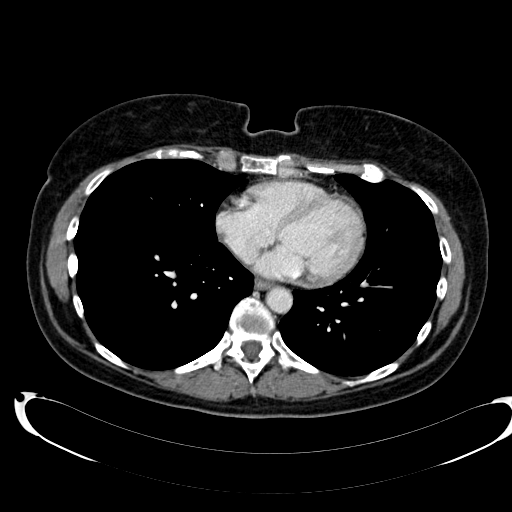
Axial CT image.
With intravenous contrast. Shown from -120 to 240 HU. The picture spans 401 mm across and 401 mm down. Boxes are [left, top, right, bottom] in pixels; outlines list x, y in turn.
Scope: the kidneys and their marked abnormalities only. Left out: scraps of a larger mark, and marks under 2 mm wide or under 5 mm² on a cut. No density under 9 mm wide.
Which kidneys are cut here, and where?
No kidney is on this slice, which lies roughly 10 cm above the level of the kidneys.
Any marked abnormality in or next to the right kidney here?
No.
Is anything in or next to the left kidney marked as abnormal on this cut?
No.